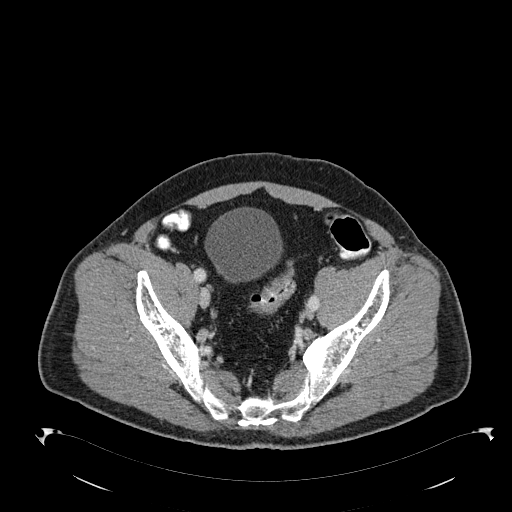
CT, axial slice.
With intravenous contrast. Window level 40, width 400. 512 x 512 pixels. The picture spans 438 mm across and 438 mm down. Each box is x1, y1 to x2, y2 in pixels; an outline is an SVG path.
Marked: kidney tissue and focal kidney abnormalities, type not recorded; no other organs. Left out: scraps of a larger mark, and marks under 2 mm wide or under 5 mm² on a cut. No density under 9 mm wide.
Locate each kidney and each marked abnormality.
No kidney is on this slice, which lies roughly 10 cm below the level of the kidneys.